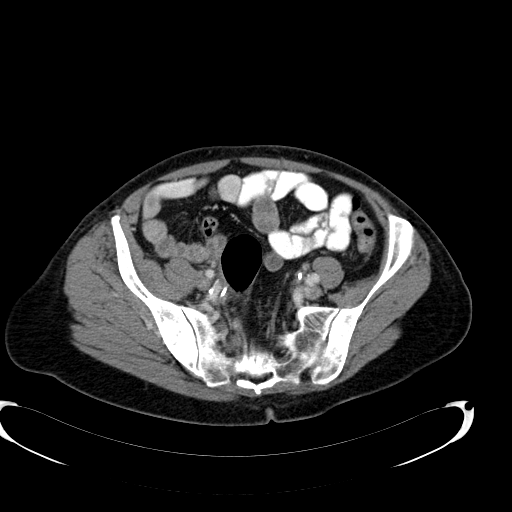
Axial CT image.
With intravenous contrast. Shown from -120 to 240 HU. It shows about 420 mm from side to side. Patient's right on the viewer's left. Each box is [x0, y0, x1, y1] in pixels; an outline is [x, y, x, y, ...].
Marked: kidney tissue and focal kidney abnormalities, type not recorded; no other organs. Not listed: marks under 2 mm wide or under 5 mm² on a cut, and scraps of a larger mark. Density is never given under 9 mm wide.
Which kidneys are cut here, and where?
This slice is roughly 10 cm below the level of the kidneys and shows no kidney.
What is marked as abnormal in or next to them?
None.